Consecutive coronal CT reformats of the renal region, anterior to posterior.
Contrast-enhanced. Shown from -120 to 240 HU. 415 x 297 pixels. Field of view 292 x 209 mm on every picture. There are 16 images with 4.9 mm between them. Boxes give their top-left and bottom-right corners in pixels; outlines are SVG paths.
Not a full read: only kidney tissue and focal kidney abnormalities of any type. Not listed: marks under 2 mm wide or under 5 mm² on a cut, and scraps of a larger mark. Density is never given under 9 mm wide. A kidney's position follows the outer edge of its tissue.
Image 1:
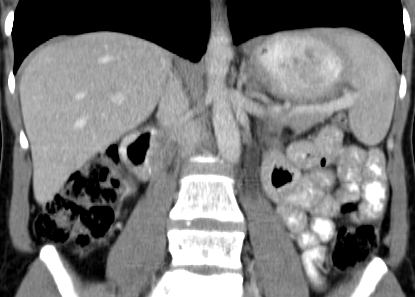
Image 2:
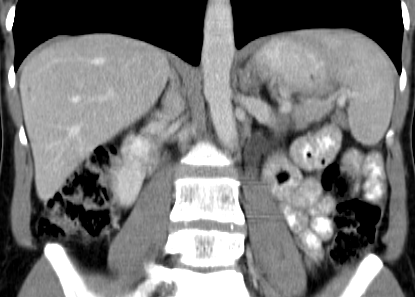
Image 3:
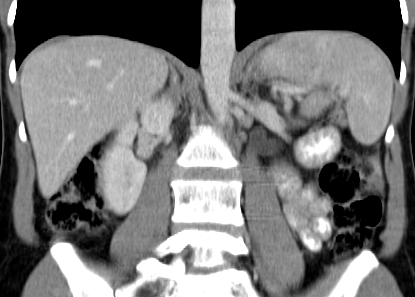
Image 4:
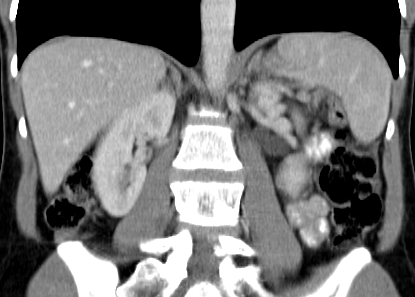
Right kidney: first seen on image 2. Left kidney: first seen on image 4. Lesion of the left kidney, anteromedial lower pole, 7 x 7 mm, seen on image 4, x1=275 y1=178 x2=286 y2=189.
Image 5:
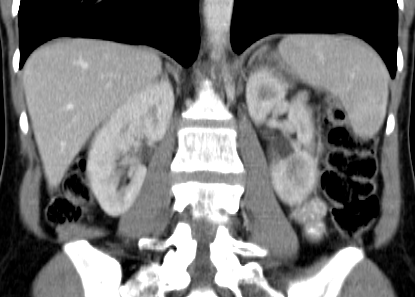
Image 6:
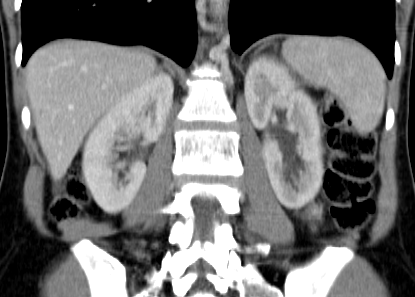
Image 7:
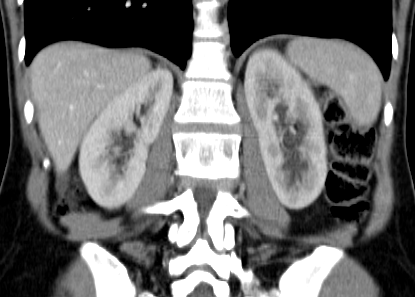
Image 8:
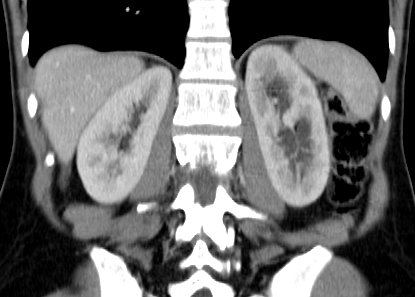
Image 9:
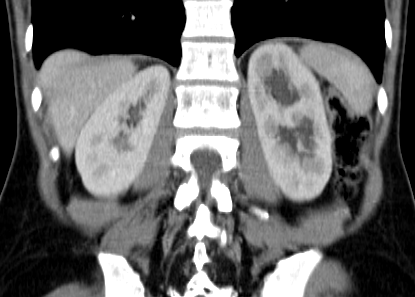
On image 5, right kidney x1=86 y1=79 x2=176 y2=219.
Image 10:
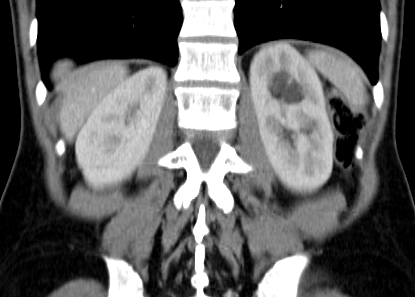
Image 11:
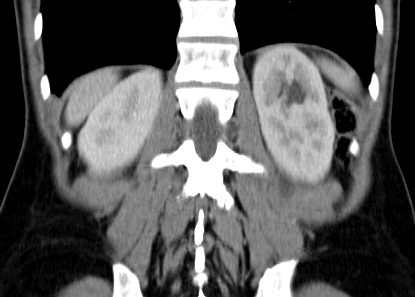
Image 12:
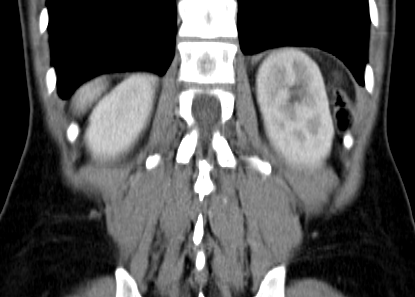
Image 12: right kidney x1=86 y1=72 x2=158 y2=160 and left kidney x1=254 y1=48 x2=336 y2=169. Images 10 to 12: no lesion recorded.
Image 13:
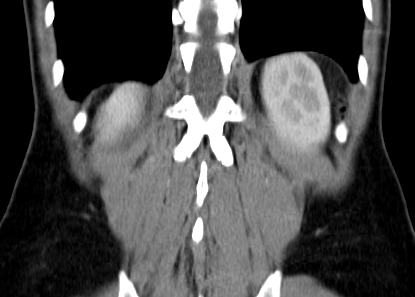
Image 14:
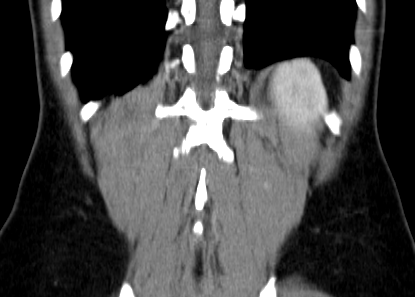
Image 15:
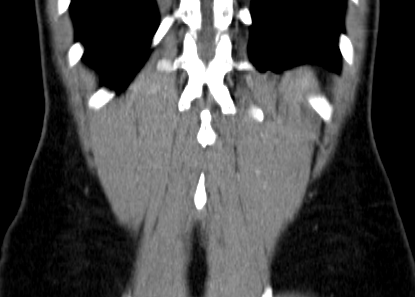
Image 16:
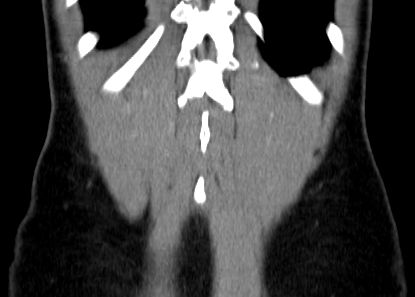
Images 13 to 16: no lesion recorded. The right kidney ends on image 13. The left kidney ends on image 15.
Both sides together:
Right kidney: about 11.5 cm long, about 150 mL of kidney tissue.
Left kidney: about 12 cm long, about 170 mL of kidney tissue, one marked lesion.